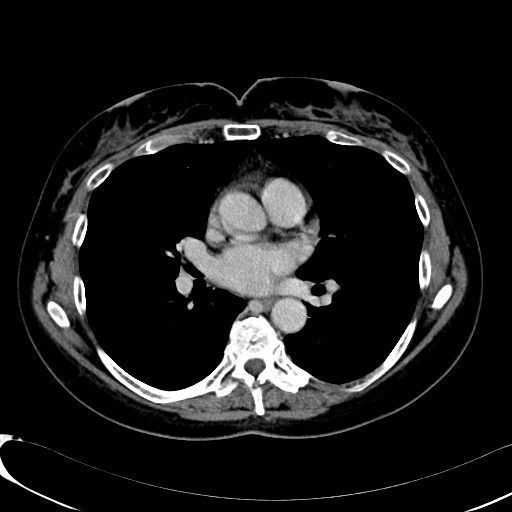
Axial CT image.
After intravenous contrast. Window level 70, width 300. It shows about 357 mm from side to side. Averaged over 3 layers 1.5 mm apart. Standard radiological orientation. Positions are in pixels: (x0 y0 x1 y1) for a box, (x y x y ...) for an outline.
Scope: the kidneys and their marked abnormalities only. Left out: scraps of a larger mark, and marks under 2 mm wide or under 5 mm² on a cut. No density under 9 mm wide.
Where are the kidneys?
No kidney is on this slice, which lies roughly 13 cm above the level of the kidneys.
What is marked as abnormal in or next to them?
None.